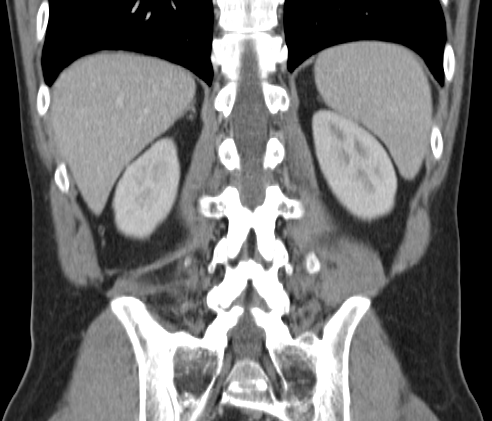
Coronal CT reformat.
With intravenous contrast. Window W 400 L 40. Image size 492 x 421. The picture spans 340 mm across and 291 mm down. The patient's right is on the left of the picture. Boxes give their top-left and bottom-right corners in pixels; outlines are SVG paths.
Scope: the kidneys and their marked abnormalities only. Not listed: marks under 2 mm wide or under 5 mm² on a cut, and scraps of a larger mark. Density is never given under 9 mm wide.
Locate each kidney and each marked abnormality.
Right kidney tissue: outline M162 139H170L174 143L175 148L177 150L180 177L175 192V199L165 218L156 226L148 236L144 238L133 237L123 232L120 229L117 221V214L114 208V202L118 184L126 169L134 161L142 156L152 145Z. Left kidney tissue: outline M318 111H333L337 115L344 117L347 121L357 124L381 143L385 151L392 159L391 163L397 176V188L394 194L395 199L391 209L385 215L373 219H361L347 209L332 193L329 184L322 172L316 152L313 120L315 114Z.
No lesion is recorded in either kidney on this cut.